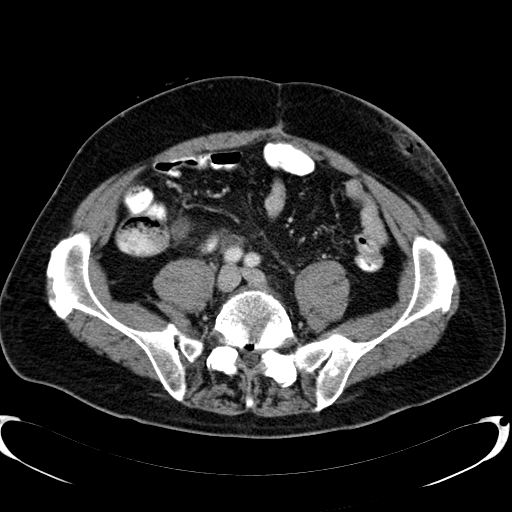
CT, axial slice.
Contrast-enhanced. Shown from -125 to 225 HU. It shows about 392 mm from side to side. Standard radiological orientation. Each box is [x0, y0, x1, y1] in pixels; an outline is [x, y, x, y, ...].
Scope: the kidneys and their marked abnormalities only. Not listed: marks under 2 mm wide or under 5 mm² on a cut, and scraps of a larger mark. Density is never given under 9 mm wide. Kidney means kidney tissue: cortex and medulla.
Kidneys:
The slice lies below the level of the kidneys, by roughly 4 cm; no kidney tissue is cut.